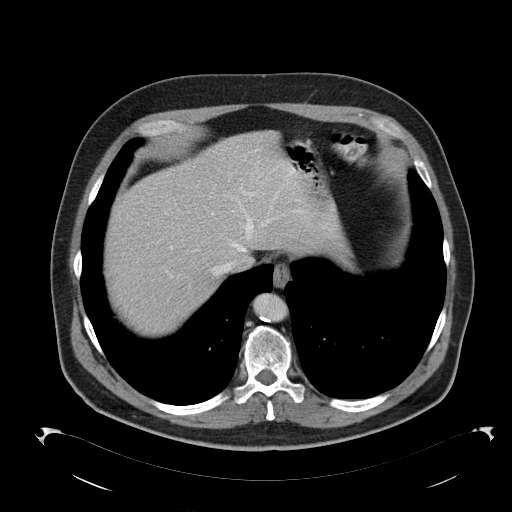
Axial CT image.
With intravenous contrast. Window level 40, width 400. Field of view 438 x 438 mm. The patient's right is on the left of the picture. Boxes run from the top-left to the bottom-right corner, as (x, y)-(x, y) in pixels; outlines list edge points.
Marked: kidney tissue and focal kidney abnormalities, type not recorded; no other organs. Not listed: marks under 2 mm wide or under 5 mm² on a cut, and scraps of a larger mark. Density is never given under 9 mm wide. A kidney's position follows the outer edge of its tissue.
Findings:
This slice is roughly 6 cm above the level of the kidneys and shows no kidney.